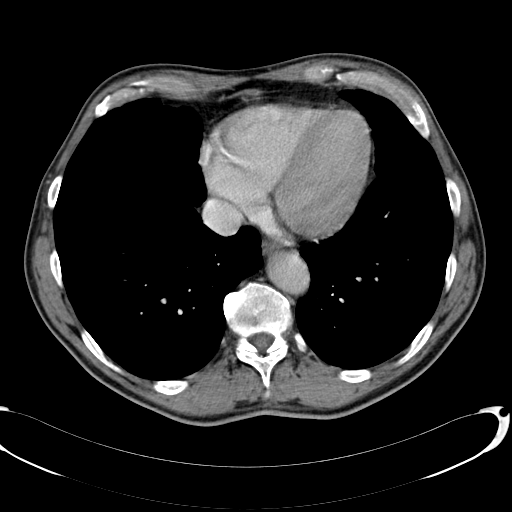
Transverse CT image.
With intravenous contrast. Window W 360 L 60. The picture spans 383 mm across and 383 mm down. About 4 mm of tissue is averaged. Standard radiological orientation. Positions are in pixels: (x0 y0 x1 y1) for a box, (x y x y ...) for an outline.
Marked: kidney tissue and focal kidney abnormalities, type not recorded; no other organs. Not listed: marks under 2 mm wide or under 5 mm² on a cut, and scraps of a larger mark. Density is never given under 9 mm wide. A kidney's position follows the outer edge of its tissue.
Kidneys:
No kidney is on this slice, which lies about 7 cm above the level of the kidneys.